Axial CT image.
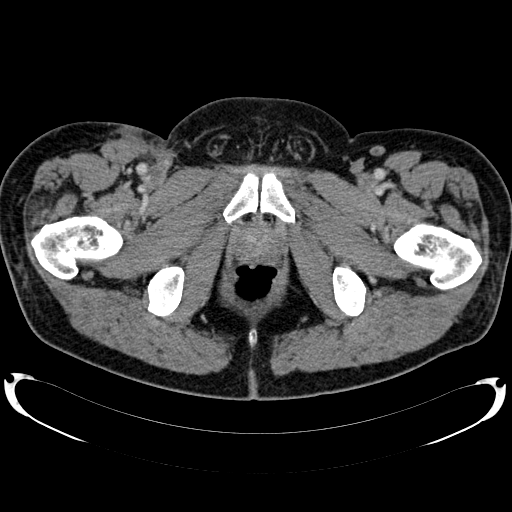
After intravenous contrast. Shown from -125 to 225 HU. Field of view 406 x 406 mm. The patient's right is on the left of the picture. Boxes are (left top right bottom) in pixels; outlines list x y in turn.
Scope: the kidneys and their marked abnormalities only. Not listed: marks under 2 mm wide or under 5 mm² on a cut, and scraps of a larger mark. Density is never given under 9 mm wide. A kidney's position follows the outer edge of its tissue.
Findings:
The slice lies below the level of the kidneys, by about 21 cm; no kidney tissue is cut.